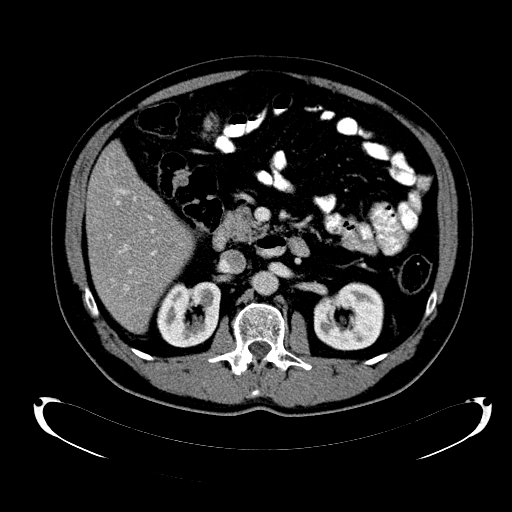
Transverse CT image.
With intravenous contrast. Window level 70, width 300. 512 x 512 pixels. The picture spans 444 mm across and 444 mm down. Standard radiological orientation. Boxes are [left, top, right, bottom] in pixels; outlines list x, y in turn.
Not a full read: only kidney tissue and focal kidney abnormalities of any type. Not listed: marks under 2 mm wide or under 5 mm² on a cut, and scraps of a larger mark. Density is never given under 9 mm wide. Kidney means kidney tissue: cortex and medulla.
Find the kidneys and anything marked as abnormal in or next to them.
Right kidney tissue: outline [201, 282, 213, 283, 217, 285, 221, 290, 219, 320, 215, 331, 206, 341, 195, 346, 177, 347, 169, 344, 163, 339, 157, 326, 159, 309, 164, 298, 171, 289, 179, 283, 185, 285, 188, 289, 191, 289]. Left kidney tissue: outline [350, 283, 360, 283, 367, 285, 373, 288, 379, 294, 383, 304, 383, 324, 379, 336, 368, 347, 354, 350, 342, 350, 332, 347, 317, 336, 314, 327, 314, 315, 316, 306, 323, 300, 329, 300, 331, 302, 329, 315, 332, 322, 336, 324, 339, 328, 350, 328, 350, 317, 354, 315, 354, 312, 350, 307, 341, 306, 339, 295, 341, 289].
No lesion is recorded in either kidney on this cut.